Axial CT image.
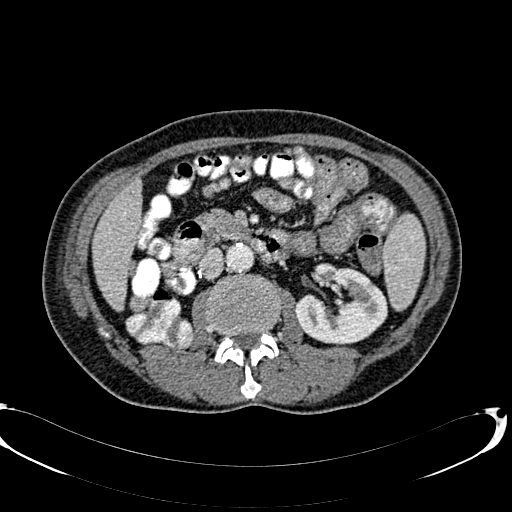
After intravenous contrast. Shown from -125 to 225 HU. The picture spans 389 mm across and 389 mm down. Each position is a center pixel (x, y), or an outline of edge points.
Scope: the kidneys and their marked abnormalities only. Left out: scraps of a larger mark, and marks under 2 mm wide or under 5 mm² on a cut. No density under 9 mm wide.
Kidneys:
The right renal fossa holds no kidney. Left kidney tissue: outline (322, 263) (336, 267) (337, 269) (350, 269) (361, 272) (363, 275) (369, 278) (370, 281) (376, 287) (378, 287) (386, 297) (388, 305) (388, 315) (382, 323) (382, 325) (379, 326) (369, 337) (364, 338) (361, 341) (354, 342) (353, 344) (343, 345) (330, 344) (329, 342) (320, 341) (305, 333) (299, 320) (297, 319) (296, 313) (297, 303) (304, 296) (315, 296) (325, 305) (326, 311) (332, 313) (333, 315) (337, 315) (340, 312) (340, 309) (346, 303) (349, 303) (354, 299) (350, 296) (349, 291) (340, 284) (338, 284) (335, 280) (313, 278) (313, 271) (317, 266) (321, 265).
No lesion is recorded in the left kidney on this cut.